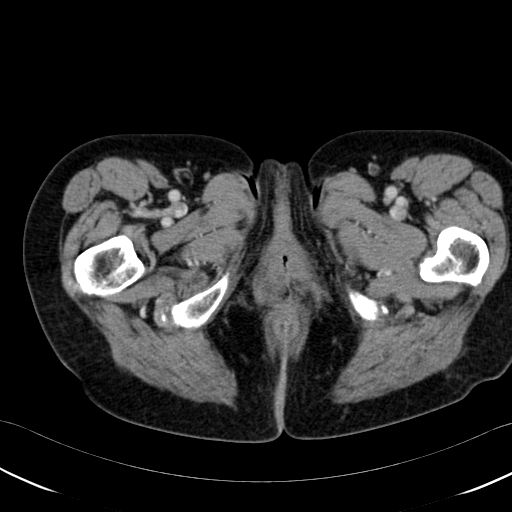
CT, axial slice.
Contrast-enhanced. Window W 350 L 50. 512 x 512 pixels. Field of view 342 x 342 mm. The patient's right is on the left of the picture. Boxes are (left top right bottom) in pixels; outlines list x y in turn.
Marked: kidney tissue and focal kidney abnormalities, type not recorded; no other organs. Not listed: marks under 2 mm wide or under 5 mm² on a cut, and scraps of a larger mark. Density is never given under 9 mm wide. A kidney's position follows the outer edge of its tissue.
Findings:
The slice lies below the level of the kidneys, by roughly 19 cm; no kidney tissue is cut.